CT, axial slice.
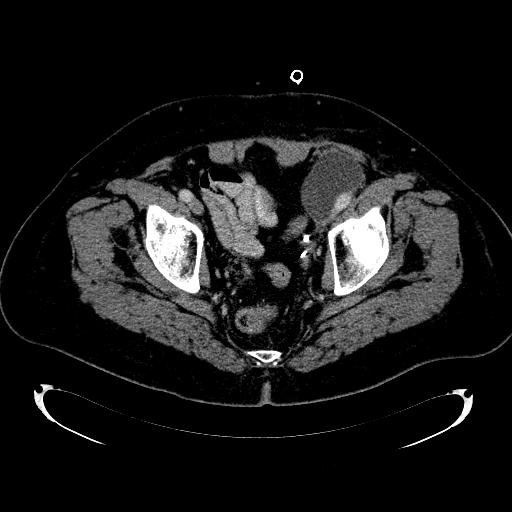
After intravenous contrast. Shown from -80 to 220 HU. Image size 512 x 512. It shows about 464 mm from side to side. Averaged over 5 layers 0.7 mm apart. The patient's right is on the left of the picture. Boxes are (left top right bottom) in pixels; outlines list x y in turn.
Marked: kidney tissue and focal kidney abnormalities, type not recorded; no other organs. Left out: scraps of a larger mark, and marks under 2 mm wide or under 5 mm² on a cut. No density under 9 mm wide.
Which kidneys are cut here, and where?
No kidney is on this slice, which lies about 16 cm below the level of the kidneys.
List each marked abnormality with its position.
None.